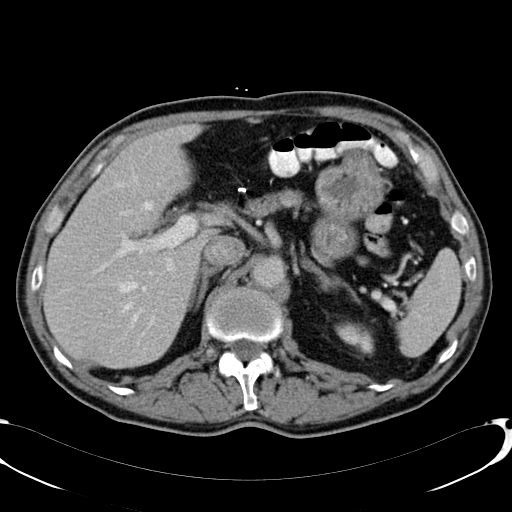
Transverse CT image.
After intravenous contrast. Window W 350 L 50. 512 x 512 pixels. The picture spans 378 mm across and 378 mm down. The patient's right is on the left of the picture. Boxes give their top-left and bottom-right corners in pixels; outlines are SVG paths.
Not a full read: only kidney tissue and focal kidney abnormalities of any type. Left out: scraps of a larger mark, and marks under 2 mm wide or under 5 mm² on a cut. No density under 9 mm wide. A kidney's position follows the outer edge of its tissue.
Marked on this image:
The right kidney is not seen on this cut. The left renal parenchyma is at x1=334 y1=322 x2=376 y2=356, cut through its upper third.
No focal abnormality is marked in the left kidney on this image.